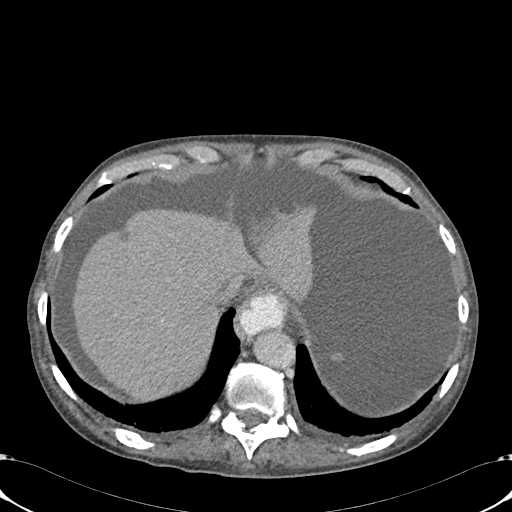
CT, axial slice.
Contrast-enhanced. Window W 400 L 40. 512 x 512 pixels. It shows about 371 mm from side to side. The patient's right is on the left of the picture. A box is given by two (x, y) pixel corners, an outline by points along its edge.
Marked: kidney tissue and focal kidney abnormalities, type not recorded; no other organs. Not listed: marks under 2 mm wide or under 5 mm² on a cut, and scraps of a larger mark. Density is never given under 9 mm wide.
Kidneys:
The slice lies above the level of the kidneys, by about 8 cm; no kidney tissue is cut.